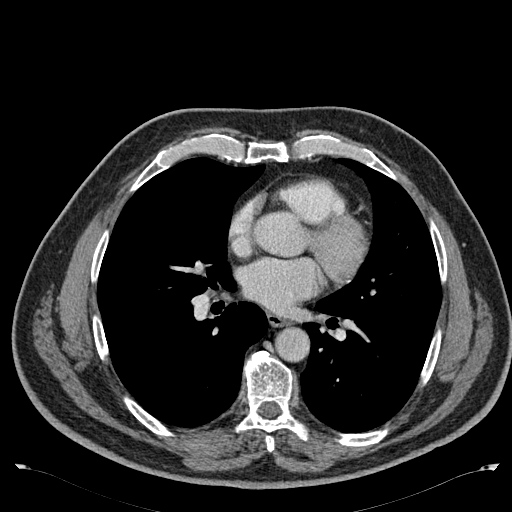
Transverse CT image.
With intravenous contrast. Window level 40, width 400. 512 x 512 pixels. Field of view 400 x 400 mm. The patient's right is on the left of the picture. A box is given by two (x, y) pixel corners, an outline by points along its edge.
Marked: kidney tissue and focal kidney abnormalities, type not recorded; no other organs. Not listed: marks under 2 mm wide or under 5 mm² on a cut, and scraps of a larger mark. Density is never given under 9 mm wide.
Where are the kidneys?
This slice is roughly 12 cm above the level of the kidneys and shows no kidney.
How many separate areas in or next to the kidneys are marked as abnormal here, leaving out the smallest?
None.